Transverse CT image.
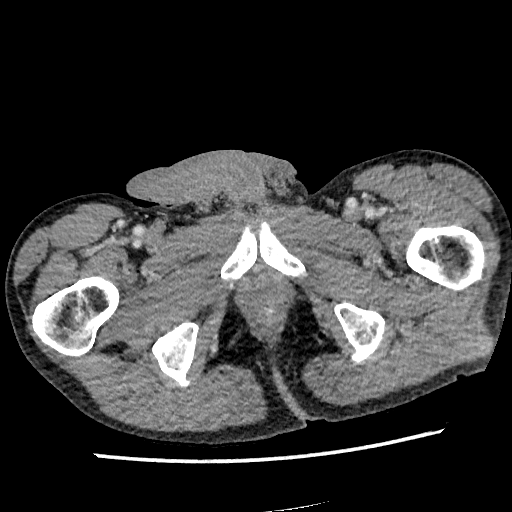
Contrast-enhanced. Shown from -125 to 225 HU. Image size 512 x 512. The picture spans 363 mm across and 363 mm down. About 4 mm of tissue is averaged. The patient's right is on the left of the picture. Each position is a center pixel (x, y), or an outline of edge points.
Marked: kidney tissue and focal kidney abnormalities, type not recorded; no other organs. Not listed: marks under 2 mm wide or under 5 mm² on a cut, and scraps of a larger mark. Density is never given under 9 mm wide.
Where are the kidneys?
No kidney is on this slice, which lies about 19 cm below the level of the kidneys.
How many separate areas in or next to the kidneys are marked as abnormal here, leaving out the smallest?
None.